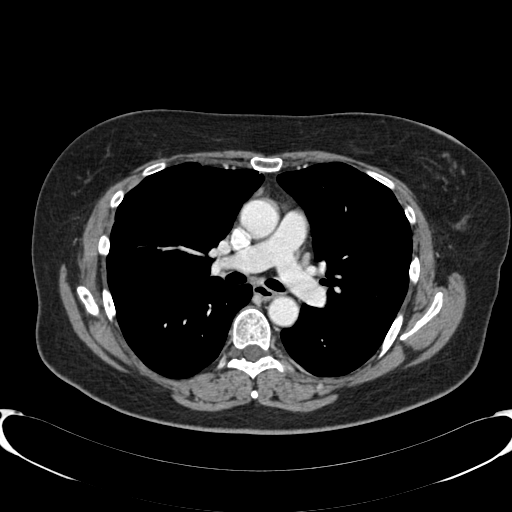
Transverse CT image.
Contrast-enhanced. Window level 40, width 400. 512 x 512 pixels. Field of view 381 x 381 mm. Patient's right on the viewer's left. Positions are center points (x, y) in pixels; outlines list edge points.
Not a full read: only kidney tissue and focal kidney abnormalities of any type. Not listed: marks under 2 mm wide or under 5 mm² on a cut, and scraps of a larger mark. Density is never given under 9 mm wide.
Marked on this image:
No kidney is on this slice, which lies roughly 16 cm above the level of the kidneys.